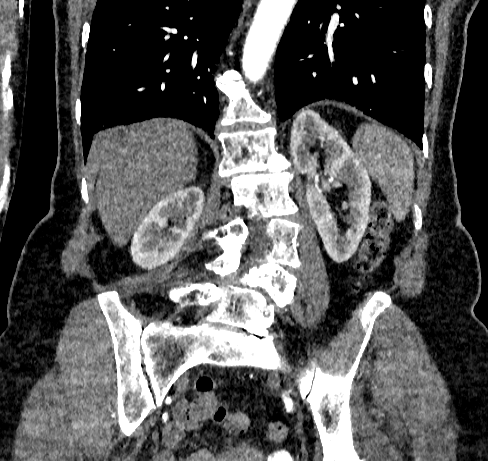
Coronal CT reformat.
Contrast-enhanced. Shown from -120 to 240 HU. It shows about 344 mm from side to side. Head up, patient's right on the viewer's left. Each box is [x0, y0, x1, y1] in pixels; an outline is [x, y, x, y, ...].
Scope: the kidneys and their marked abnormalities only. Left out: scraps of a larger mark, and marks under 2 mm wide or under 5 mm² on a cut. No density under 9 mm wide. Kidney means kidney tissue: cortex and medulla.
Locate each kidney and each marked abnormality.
The right renal parenchyma is at [129, 185, 207, 270]. Left kidney tissue: [289, 108, 373, 264].
No abnormality is recorded in either kidney on this cut.